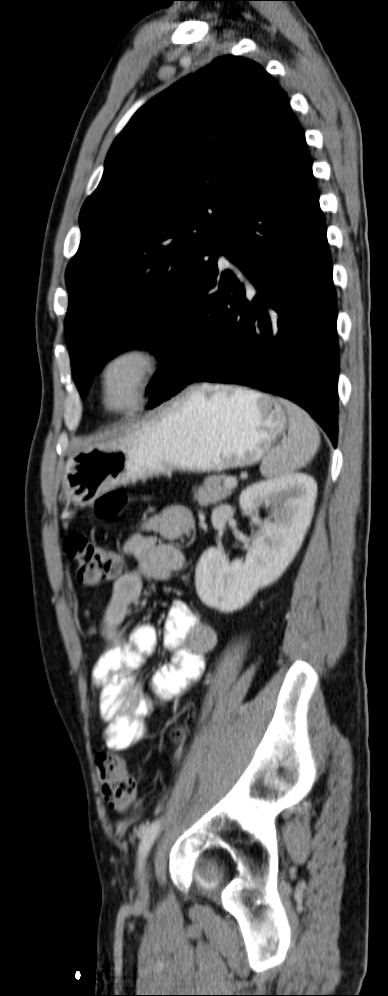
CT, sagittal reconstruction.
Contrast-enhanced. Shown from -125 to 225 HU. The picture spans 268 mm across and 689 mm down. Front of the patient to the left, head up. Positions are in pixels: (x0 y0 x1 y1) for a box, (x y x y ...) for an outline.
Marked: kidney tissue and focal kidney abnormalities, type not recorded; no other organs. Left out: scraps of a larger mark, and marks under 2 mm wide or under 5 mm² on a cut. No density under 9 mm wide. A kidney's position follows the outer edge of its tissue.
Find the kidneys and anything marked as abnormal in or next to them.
The left renal parenchyma is at (193 471 319 614).
The left kidney shows no marked lesion here.